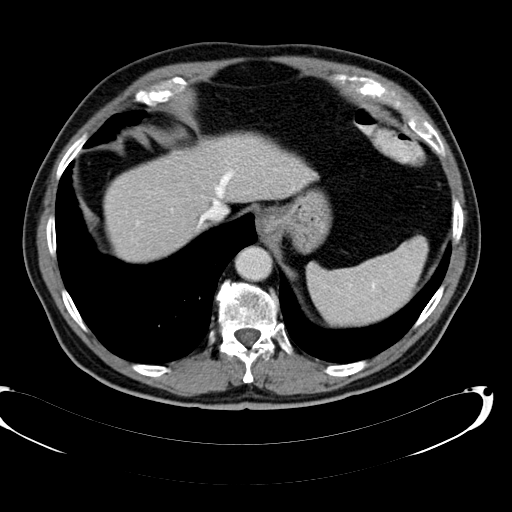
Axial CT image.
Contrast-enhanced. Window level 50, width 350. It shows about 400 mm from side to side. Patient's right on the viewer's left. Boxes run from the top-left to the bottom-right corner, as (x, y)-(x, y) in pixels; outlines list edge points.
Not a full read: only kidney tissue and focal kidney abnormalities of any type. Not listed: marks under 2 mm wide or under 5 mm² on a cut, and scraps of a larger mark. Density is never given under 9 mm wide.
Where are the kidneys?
This slice is roughly 6 cm above the level of the kidney and shows no kidney.
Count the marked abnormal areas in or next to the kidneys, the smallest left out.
None.